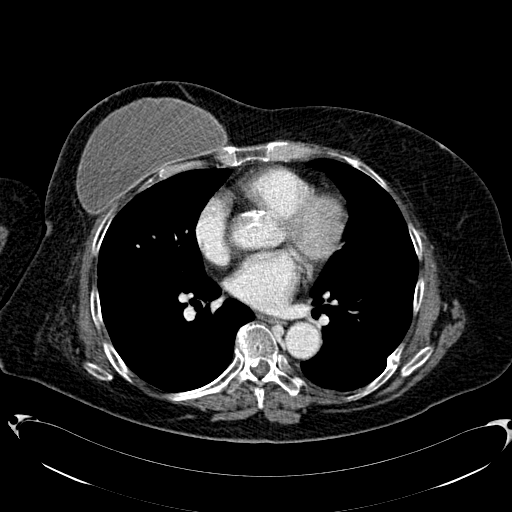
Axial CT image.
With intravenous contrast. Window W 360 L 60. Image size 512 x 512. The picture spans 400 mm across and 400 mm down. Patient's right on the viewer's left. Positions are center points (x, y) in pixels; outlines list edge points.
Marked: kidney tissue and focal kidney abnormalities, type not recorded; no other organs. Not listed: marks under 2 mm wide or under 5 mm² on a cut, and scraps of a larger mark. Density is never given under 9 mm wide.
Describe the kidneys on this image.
No kidney is on this slice, which lies roughly 12 cm above the level of the kidneys.